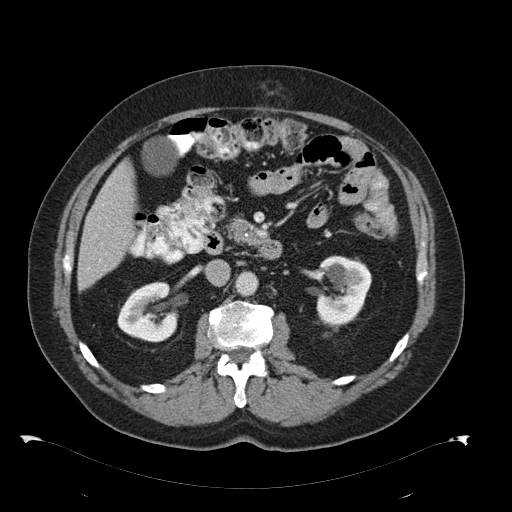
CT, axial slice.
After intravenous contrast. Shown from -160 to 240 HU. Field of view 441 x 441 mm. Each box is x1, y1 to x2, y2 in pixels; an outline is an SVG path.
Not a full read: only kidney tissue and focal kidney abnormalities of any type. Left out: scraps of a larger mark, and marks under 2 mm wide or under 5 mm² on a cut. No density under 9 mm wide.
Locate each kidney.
Right kidney tissue: x1=116 y1=280 x2=178 y2=343. Left kidney tissue: outline M330 257H344L350 260L361 262L367 267L372 279L367 292L365 302L363 303L358 315L349 322L340 325L326 323L320 317L317 309L319 294L332 298H336L343 296L346 292L345 286L337 289L334 282H340L344 278V270L341 266H331L329 269V276L320 268V264L325 259Z.
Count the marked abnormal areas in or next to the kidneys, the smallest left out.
One.
- The left kidney has an abnormality of 16 by 14 mm, anterior part, at x1=328 y1=264 x2=345 y2=283; average density 10 HU, near water density.
The right kidney shows no marked abnormality here.